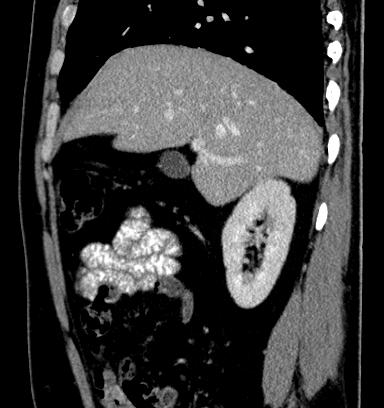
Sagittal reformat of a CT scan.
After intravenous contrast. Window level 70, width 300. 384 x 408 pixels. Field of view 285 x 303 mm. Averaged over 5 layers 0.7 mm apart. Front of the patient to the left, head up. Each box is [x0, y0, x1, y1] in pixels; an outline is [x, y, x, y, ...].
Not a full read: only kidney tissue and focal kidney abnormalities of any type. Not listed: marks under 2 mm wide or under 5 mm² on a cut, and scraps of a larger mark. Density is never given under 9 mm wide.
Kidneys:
Right kidney tissue: outline [267, 180, 279, 181, 290, 188, 296, 203, 296, 221, 286, 257, 274, 286, 267, 297, 262, 302, 257, 306, 246, 309, 241, 308, 236, 303, 228, 288, 226, 267, 223, 255, 223, 232, 232, 212, 244, 195, 254, 186].
The right kidney shows no marked focal abnormality here.